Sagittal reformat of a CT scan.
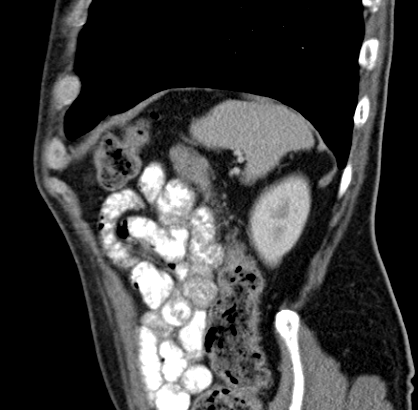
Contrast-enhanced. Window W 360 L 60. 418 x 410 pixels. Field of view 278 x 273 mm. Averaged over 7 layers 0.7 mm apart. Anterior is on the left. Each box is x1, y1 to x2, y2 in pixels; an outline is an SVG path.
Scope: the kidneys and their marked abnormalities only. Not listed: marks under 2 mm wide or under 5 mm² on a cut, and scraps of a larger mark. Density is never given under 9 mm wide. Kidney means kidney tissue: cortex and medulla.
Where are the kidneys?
Left kidney tissue: outline M290 177H301L308 183L310 195V209L301 234L294 246L276 265L270 266L262 260L253 245L251 239L252 213L255 205L265 191L277 183Z.
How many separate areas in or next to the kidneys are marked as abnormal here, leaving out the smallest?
None.
No focal abnormality is marked in the left kidney on this image.